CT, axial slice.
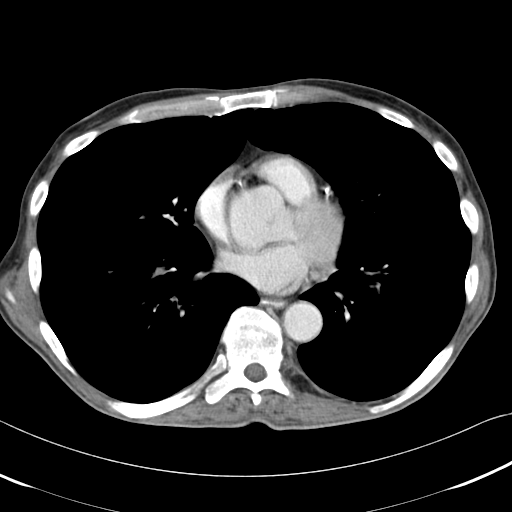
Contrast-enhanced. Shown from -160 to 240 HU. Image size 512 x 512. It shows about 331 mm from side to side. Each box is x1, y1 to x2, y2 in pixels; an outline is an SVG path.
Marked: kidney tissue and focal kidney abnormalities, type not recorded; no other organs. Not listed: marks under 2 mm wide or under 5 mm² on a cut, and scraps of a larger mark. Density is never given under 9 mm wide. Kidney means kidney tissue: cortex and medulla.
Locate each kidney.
No kidney is on this slice, which lies about 8 cm above the level of the kidneys.
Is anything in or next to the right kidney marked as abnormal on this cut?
No.
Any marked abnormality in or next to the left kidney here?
No.